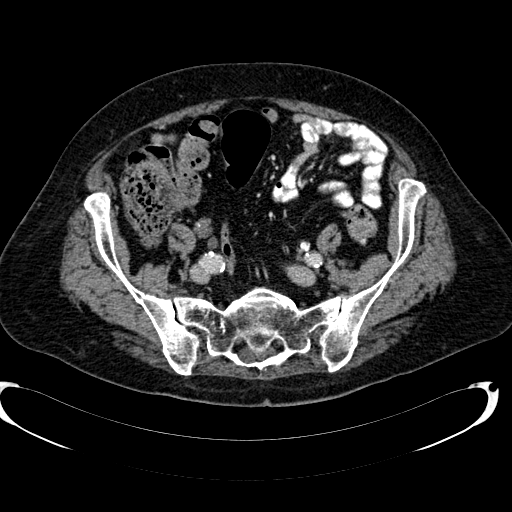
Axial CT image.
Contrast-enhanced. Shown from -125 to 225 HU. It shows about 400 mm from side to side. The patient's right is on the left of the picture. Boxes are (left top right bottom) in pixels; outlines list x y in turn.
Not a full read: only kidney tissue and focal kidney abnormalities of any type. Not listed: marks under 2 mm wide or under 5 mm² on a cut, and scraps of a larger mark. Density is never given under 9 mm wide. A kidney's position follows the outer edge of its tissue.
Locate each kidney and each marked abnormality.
The slice lies below the level of the kidneys, by about 5 cm; no kidney tissue is cut.